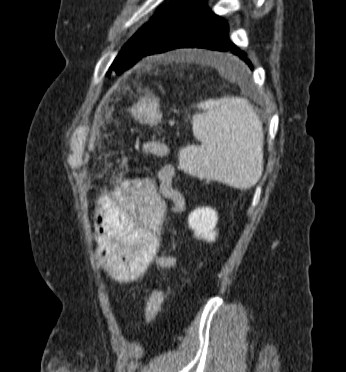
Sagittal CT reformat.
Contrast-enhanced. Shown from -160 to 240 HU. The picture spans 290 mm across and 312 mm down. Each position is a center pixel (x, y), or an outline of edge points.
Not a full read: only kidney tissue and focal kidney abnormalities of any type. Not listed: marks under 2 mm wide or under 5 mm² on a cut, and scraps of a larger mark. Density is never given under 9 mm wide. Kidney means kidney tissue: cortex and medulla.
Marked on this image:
Left kidney tissue: outline (196, 208) (212, 208) (217, 213) (216, 236) (215, 239) (209, 242) (207, 240) (203, 240) (195, 236) (195, 234) (190, 229) (189, 215).
No focal abnormality is marked in the left kidney on this image.